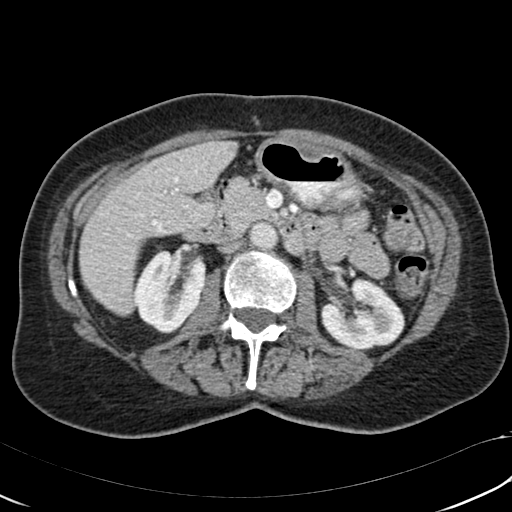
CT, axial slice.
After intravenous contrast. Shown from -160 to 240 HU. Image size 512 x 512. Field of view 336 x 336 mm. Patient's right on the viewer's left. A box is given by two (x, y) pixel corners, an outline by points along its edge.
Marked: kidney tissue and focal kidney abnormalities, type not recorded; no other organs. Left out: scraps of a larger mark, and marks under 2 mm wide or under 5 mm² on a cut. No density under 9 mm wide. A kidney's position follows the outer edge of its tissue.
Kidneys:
Right kidney tissue: outline (165, 250) (170, 252) (172, 257) (172, 268) (170, 270) (171, 273) (169, 286) (170, 291) (172, 293) (177, 293) (183, 288) (184, 273) (188, 270) (191, 265) (194, 263) (202, 262) (205, 266) (204, 288) (201, 293) (197, 309) (176, 331) (172, 331) (169, 333) (163, 333) (149, 325) (148, 322) (141, 317) (139, 310) (136, 308) (135, 300) (136, 285) (143, 270) (156, 255); the slice crosses its interpolar region. Left kidney tissue: outline (356, 281) (365, 281) (375, 285) (395, 303) (403, 314) (404, 328) (400, 335) (393, 342) (387, 345) (376, 345) (368, 349) (353, 349) (351, 346) (346, 345) (334, 338) (333, 335) (327, 330) (322, 317) (323, 308) (326, 305) (330, 304) (332, 306) (335, 306) (341, 314) (350, 321) (357, 318) (362, 313) (370, 314) (373, 311) (368, 305) (362, 303) (356, 298) (353, 291) (354, 283), cut through its interpolar region.
No focal abnormality is marked in either kidney on this image.